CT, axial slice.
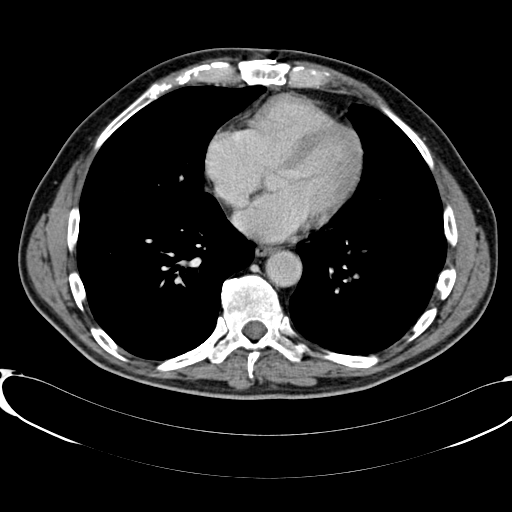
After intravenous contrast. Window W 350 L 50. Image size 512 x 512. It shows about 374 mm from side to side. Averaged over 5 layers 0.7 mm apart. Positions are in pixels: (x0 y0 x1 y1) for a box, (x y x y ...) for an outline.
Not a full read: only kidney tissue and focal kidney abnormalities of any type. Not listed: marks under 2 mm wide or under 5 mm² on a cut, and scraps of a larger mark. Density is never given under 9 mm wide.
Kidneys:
This slice is about 9 cm above the level of the kidneys and shows no kidney.